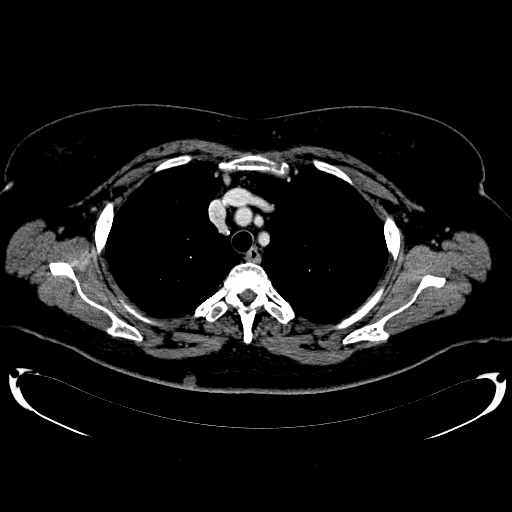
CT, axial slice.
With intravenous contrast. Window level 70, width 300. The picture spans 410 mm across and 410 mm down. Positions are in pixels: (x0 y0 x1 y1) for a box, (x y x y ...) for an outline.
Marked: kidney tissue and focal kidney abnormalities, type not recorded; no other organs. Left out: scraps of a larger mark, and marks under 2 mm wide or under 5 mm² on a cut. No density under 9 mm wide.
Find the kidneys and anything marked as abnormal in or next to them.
This slice is roughly 27 cm above the level of the kidney and shows no kidney.